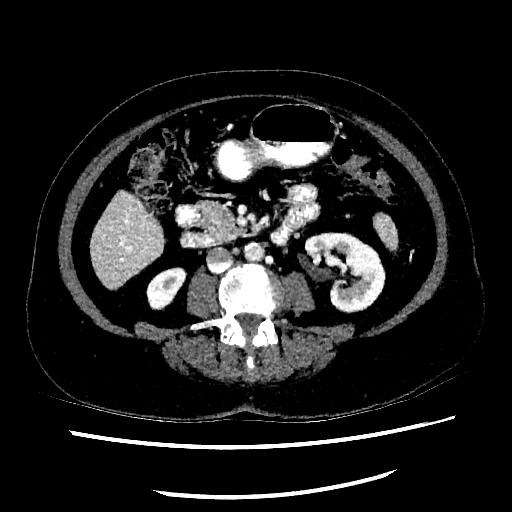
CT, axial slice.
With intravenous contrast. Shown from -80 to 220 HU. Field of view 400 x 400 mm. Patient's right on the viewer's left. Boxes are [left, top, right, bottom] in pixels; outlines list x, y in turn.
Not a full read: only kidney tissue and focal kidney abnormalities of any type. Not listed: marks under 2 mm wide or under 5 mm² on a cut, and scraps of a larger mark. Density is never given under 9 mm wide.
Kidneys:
Right kidney tissue: outline [179, 268, 183, 269, 186, 272, 187, 278, 181, 286, 177, 295, 162, 309, 156, 310, 151, 308, 149, 304, 148, 295, 151, 281, 166, 270]; the slice crosses its lower third. Left kidney tissue: outline [318, 234, 349, 234, 350, 236, 371, 247, 377, 252, 385, 269, 385, 282, 381, 292, 371, 305, 364, 309, 354, 311, 340, 310, 333, 303, 331, 297, 332, 290, 336, 288, 352, 287, 359, 279, 359, 277, 357, 272, 348, 265, 345, 260, 345, 257, 335, 250, 325, 249, 315, 254, 310, 254, 308, 252, 306, 243, 312, 237]; the slice crosses its middle third.
No focal abnormality is marked in either kidney on this image.